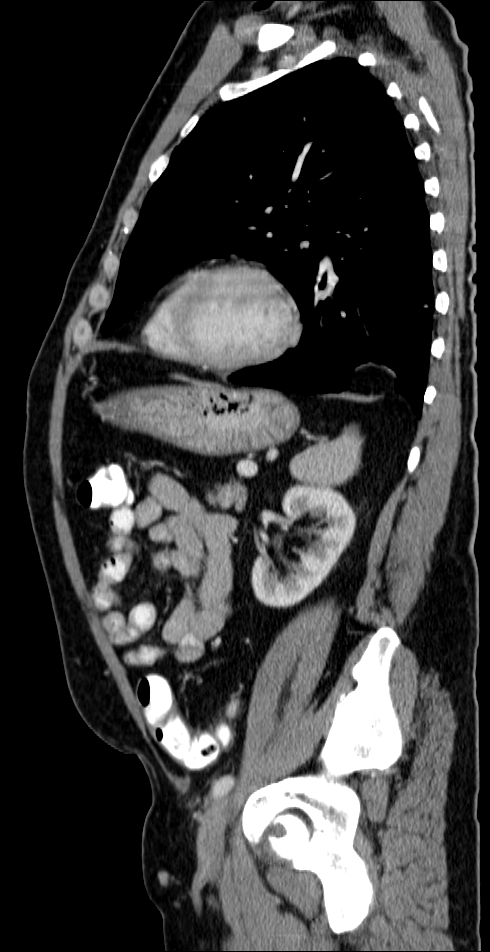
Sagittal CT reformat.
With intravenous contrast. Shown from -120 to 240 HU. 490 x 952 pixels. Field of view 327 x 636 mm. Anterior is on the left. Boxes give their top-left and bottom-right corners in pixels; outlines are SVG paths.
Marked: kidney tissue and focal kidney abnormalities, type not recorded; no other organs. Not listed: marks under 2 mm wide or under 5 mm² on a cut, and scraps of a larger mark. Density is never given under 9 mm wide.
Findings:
The left renal parenchyma is at x1=249 y1=483 x2=358 y2=610.
No focal lesion is recorded in the left kidney on this cut.